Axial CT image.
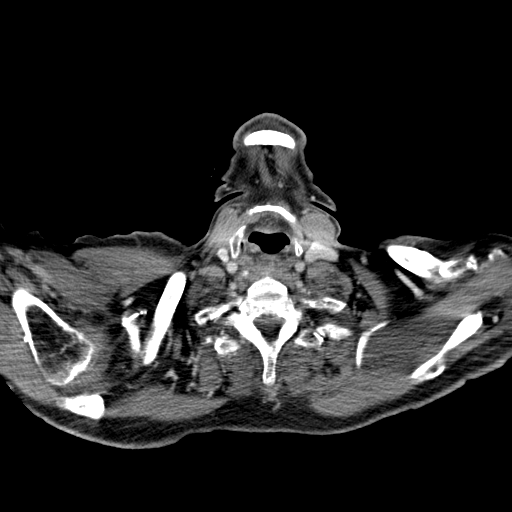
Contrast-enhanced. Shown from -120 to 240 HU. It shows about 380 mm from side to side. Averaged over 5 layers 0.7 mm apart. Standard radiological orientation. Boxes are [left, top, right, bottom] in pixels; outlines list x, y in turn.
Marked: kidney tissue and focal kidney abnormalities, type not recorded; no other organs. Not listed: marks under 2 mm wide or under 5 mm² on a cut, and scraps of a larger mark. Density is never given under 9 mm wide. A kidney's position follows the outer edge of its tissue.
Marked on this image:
No kidney is on this slice, which lies about 28 cm above the level of the kidney.